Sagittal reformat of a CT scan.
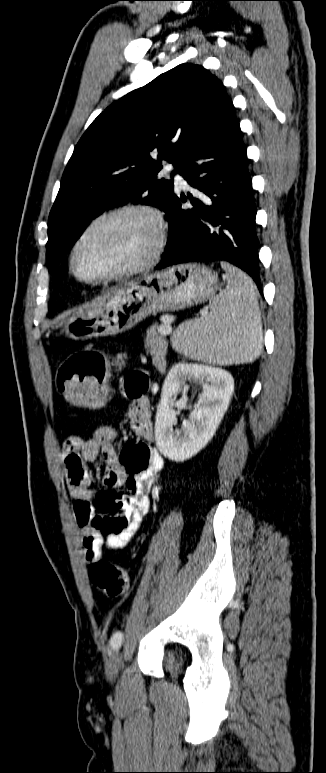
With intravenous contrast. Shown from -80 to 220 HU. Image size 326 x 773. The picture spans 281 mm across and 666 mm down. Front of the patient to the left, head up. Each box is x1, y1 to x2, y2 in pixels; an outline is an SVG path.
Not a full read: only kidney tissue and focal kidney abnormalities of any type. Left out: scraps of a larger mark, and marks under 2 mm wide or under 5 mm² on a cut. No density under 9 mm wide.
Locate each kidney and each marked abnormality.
Left kidney tissue: outline M180 362H195L197 364H203L205 366L221 367L225 369L232 378L234 393L232 395L227 412L224 414V417L220 425L218 426L214 437L211 439L207 446L203 448L193 458L185 462H171L160 453L156 446V412L160 401V396L162 394V388L167 376L169 372Z.
No focal abnormality is recorded in the left kidney on this cut.